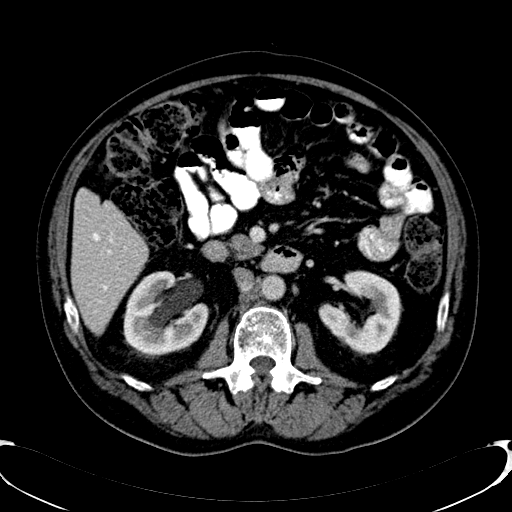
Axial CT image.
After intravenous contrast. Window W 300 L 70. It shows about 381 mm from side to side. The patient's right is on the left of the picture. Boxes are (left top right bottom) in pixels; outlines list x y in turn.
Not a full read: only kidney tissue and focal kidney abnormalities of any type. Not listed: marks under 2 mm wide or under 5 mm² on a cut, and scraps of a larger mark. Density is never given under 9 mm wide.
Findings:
Right kidney tissue: outline (157 271 168 271 169 273 172 273 175 277 175 284 171 288 165 289 156 298 155 301 157 304 152 314 152 319 154 324 156 324 158 327 168 327 176 320 178 320 180 317 182 317 187 310 199 304 207 306 208 317 207 323 204 326 202 333 200 334 198 339 194 343 190 344 188 347 182 348 179 351 164 353 163 355 149 355 148 353 137 351 131 345 126 343 124 333 125 313 126 305 128 304 130 294 133 292 136 286 144 279 146 275 156 273), at the level of its mid portion. Left kidney tissue: outline (349 271 367 271 368 273 379 275 380 277 384 278 385 280 394 285 398 290 400 305 402 306 402 310 400 311 399 324 395 330 394 336 388 342 386 347 378 352 361 353 355 351 354 349 345 344 343 341 341 341 338 337 333 335 331 330 321 320 320 308 324 304 329 304 335 306 336 308 343 309 351 318 352 322 359 325 360 327 363 325 368 318 374 315 375 310 370 300 363 297 357 297 349 292 347 283 344 280 344 275), cut through its mid portion.
No focal lesion is recorded in either kidney on this cut.